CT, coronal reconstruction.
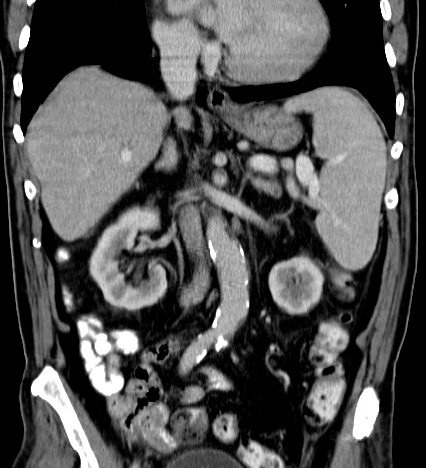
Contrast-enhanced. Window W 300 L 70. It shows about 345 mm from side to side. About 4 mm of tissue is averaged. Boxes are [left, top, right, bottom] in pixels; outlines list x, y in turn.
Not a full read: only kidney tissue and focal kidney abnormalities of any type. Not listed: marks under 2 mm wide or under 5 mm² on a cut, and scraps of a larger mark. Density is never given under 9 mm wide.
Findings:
The right renal parenchyma is at [87, 205, 169, 313]. The left renal parenchyma is at [267, 253, 326, 318].
No abnormality is recorded in the left kidney on this cut.